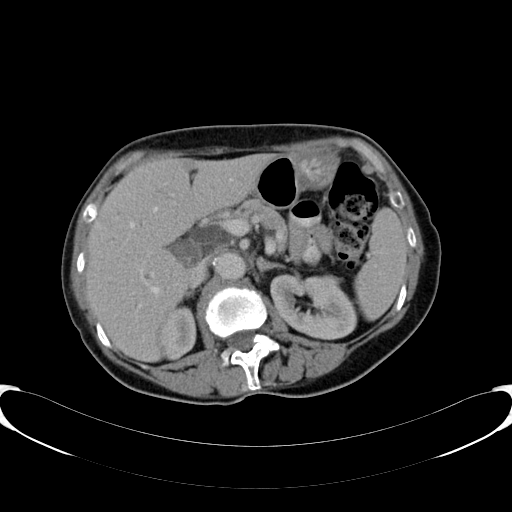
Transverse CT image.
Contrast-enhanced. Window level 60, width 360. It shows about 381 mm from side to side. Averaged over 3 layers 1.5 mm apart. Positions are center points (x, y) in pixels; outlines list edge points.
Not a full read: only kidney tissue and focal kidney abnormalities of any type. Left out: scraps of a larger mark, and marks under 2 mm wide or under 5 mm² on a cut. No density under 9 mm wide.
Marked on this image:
Right kidney tissue: outline (179, 308) (188, 308) (193, 313) (196, 326) (196, 342) (193, 348) (188, 353) (176, 360) (169, 360) (164, 351) (161, 335) (170, 314) (174, 310), cut through its upper third. Left kidney tissue: outline (283, 275) (293, 276) (302, 281) (310, 276) (320, 276) (326, 277) (337, 282) (350, 299) (355, 309) (357, 315) (356, 328) (346, 337) (334, 340) (321, 340) (303, 334) (291, 327) (280, 315) (270, 293) (270, 284) (272, 280) (278, 276).
No focal abnormality is marked in either kidney on this image.